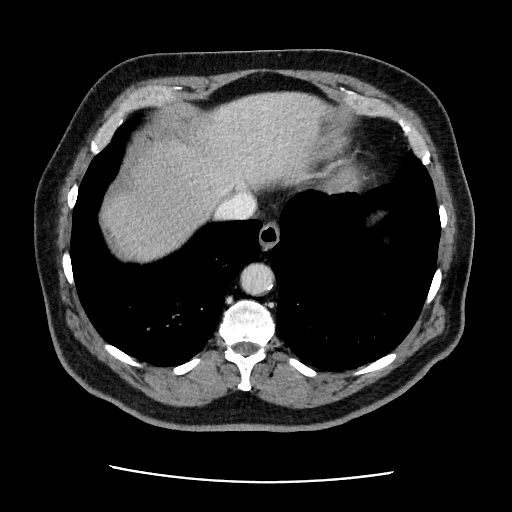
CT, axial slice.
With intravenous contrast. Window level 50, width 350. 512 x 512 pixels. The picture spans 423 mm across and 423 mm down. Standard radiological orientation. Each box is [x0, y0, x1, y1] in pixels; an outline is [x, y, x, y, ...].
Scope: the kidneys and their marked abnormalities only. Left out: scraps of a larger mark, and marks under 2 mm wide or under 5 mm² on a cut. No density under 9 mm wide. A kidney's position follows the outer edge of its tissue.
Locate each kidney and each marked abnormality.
This slice is about 5 cm above the level of the kidneys and shows no kidney.